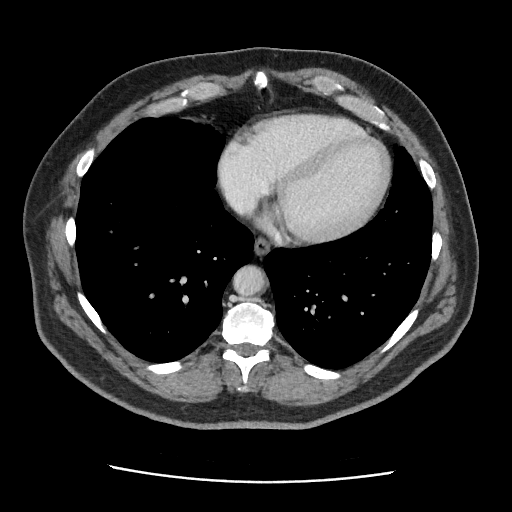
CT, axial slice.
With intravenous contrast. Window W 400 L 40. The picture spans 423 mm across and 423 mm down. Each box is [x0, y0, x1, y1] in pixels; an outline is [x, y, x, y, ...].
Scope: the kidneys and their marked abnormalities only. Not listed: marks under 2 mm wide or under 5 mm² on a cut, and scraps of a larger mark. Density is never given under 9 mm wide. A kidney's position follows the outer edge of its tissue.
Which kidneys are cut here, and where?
This slice is about 8 cm above the level of the kidneys and shows no kidney.
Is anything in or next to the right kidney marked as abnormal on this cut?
No.
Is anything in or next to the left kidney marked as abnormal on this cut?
No.